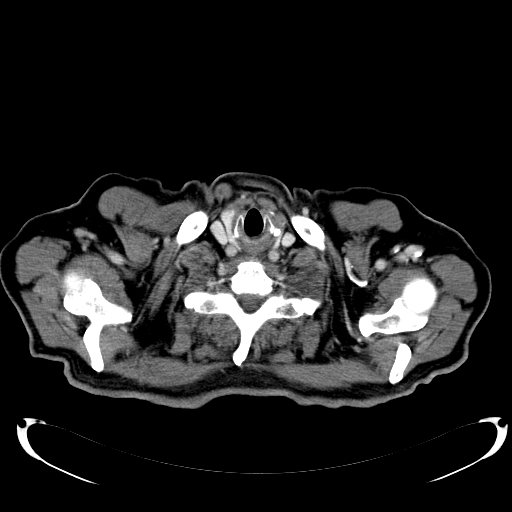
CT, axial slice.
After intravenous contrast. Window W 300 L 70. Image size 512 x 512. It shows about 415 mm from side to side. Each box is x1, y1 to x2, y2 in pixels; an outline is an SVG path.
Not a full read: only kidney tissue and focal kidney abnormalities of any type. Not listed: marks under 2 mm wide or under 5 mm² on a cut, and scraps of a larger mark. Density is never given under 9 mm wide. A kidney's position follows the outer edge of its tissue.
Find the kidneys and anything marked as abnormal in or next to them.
This slice is roughly 31 cm above the level of the kidneys and shows no kidney.